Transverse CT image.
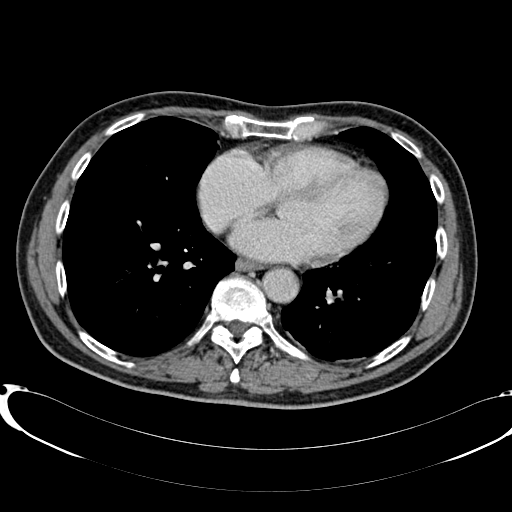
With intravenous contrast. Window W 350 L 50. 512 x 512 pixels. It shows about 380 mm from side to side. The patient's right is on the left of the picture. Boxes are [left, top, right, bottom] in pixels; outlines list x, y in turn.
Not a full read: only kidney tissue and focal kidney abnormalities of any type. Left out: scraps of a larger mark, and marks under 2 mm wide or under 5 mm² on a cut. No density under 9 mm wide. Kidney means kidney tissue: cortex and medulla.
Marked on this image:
No kidney is on this slice, which lies about 13 cm above the level of the kidney.